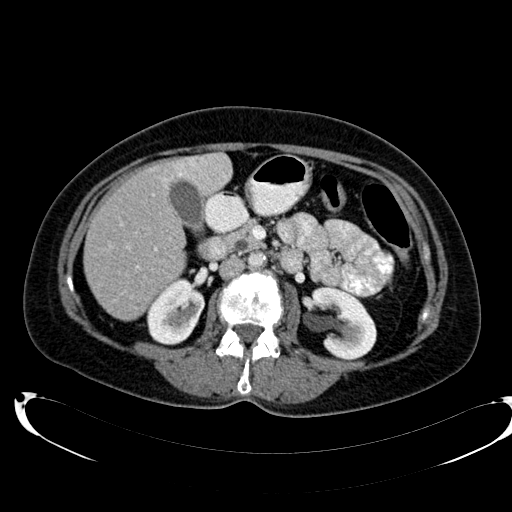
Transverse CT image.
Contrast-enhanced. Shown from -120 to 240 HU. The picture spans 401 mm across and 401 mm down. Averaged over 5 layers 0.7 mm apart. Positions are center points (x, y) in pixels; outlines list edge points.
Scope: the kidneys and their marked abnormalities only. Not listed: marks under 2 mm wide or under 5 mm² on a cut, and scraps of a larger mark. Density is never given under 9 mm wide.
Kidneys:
Right kidney tissue: outline (183, 280) (189, 282) (190, 288) (196, 294) (201, 295) (203, 297) (205, 301) (205, 308) (199, 316) (197, 325) (184, 338) (186, 340) (183, 340) (177, 344) (162, 344) (156, 341) (151, 336) (148, 326) (148, 317) (154, 304) (165, 290) (175, 282), at the level of its upper pole. Left kidney tissue: outline (327, 287) (333, 287) (344, 291) (359, 300) (361, 306) (366, 310) (366, 312) (369, 314) (374, 322) (376, 329) (376, 341) (375, 344) (366, 354) (357, 358) (340, 359) (326, 348) (326, 338) (342, 339) (348, 337) (351, 334) (350, 325) (340, 310) (330, 305) (319, 305) (313, 299) (313, 293) (316, 290) (319, 288), at the level of its mid portion.
No focal abnormality is marked in either kidney on this image.